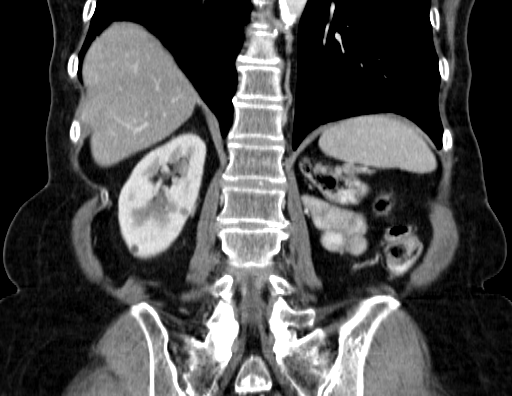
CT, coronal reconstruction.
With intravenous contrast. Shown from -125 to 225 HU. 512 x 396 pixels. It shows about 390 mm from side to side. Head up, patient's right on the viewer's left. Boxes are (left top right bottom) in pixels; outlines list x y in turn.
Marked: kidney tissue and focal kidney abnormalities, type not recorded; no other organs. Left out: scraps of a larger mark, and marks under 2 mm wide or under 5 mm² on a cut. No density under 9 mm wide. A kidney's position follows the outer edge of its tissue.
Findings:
Right kidney (117 132 208 259). The left kidney is absent.
8 x 6 mm focal abnormality of the right kidney, lateral lower third, at (130 243 140 255). The right kidney has a focal abnormality of 5 x 4 mm, medial middle third, at (179 208 188 216).